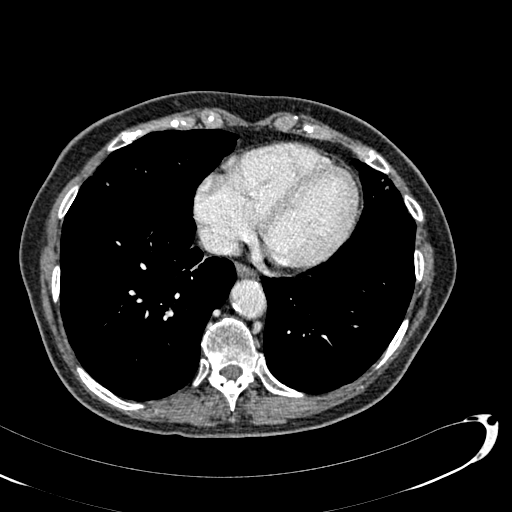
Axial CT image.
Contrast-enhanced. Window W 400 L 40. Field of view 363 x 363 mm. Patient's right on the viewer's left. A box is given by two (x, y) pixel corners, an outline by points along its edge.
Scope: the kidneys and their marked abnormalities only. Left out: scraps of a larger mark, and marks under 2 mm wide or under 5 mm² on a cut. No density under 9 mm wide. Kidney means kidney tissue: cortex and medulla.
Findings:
This slice is about 7 cm above the level of the kidneys and shows no kidney.